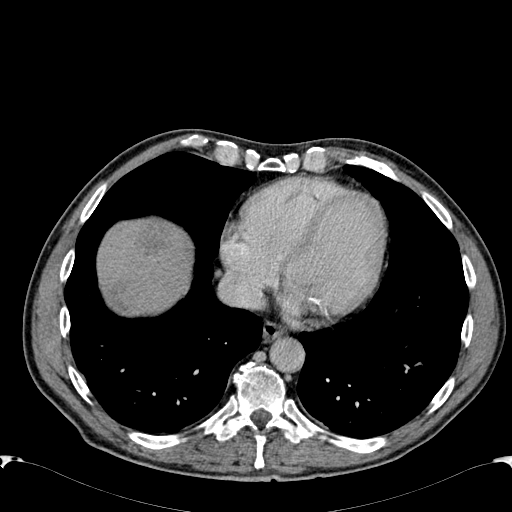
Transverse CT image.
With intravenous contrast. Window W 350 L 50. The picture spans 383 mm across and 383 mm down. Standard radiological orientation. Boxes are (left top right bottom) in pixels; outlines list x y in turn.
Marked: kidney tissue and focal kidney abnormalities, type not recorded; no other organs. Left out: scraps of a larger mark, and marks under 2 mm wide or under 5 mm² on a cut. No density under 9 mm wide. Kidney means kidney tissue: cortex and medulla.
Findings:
This slice is roughly 6 cm above the level of the kidneys and shows no kidney.